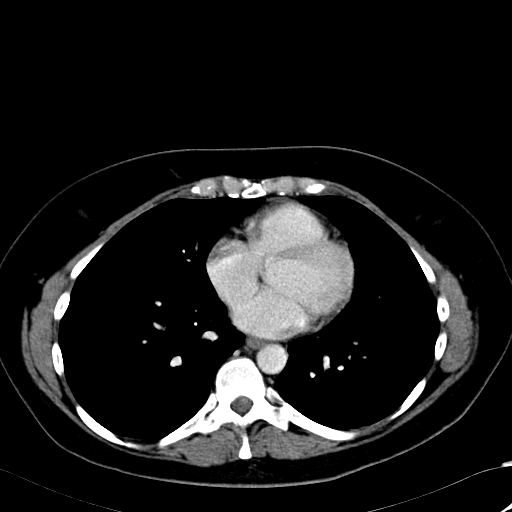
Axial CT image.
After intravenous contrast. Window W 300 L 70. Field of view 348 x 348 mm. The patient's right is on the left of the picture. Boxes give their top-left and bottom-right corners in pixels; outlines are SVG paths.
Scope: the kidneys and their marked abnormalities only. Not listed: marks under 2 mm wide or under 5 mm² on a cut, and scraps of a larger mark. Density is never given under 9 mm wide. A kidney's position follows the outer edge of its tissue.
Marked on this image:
The slice lies above the level of the kidneys, by about 9 cm; no kidney tissue is cut.